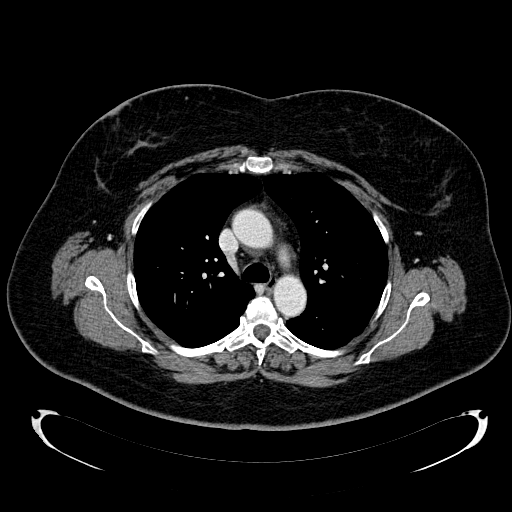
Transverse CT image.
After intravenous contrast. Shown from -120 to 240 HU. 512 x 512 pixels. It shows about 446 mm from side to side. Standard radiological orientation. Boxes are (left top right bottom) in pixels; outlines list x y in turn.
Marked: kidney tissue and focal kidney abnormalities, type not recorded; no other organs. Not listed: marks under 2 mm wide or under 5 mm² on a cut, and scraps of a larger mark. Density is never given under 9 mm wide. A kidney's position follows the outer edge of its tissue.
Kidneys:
No kidney is on this slice, which lies about 18 cm above the level of the kidneys.